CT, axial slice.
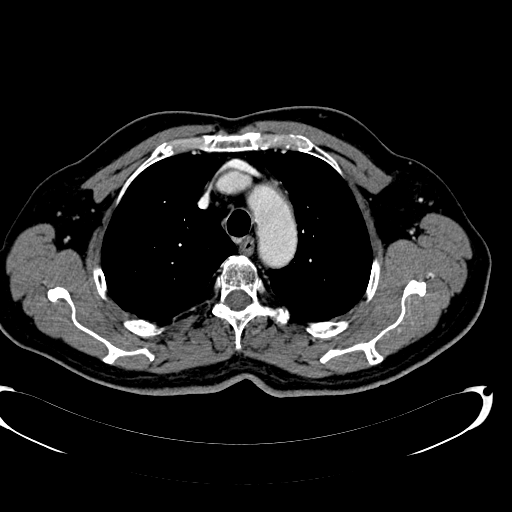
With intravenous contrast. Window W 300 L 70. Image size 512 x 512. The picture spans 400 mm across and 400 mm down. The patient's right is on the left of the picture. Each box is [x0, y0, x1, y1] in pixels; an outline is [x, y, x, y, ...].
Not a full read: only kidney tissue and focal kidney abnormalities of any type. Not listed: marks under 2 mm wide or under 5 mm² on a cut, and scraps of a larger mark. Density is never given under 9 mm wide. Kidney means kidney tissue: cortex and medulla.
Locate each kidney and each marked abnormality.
No kidney is on this slice, which lies about 24 cm above the level of the kidney.